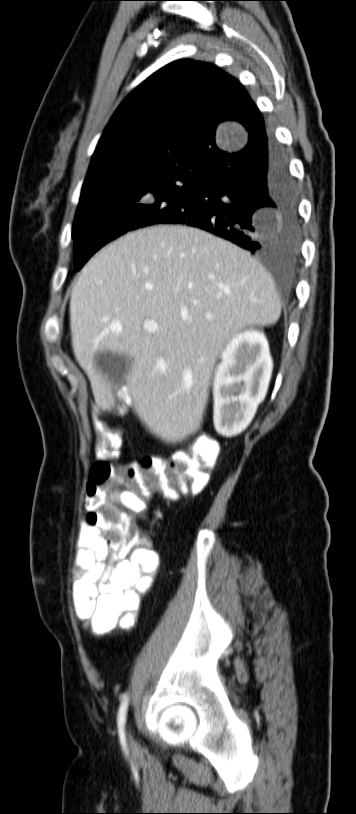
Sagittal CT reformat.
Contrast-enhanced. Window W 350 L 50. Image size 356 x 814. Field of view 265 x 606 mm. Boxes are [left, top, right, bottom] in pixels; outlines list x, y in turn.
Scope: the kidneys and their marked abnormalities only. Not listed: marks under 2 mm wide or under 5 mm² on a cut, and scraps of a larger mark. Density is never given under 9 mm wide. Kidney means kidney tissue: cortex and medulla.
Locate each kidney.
Right kidney tissue: [211, 328, 275, 439].
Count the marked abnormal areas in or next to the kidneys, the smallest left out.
None.
No focal abnormality is marked in the right kidney on this image.